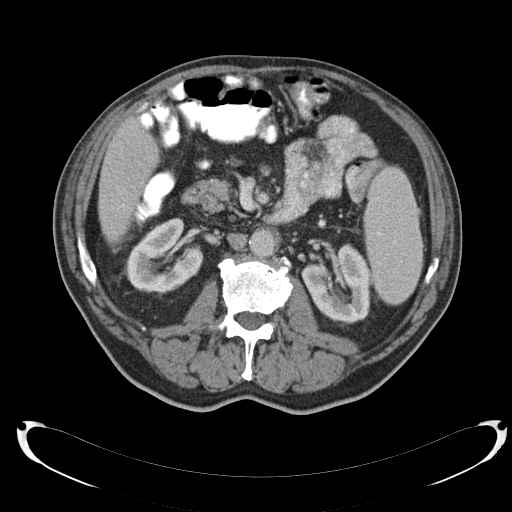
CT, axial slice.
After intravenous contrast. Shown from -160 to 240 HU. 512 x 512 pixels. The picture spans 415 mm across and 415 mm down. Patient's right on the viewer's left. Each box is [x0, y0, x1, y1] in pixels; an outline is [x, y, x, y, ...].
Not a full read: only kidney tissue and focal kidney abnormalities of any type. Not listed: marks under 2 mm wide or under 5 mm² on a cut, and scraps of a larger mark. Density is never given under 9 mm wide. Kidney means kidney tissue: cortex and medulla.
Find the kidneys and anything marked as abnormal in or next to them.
The right renal parenchyma is at [126, 218, 206, 295], at the level of its interpolar region. Left kidney [299, 244, 371, 325], cut through its interpolar region.
No focal abnormality is marked in either kidney on this image.